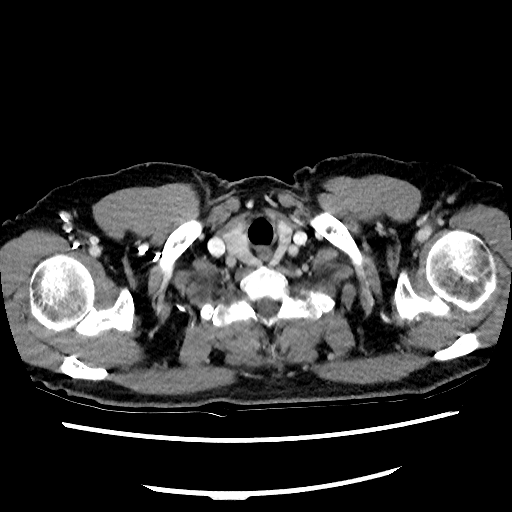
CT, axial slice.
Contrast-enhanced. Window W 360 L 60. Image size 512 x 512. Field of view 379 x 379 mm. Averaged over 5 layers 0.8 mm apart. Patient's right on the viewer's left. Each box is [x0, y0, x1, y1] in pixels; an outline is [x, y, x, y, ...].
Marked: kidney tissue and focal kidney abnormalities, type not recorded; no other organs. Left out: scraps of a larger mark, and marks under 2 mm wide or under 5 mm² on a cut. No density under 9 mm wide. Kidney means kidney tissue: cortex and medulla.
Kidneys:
This slice is about 29 cm above the level of the kidneys and shows no kidney.